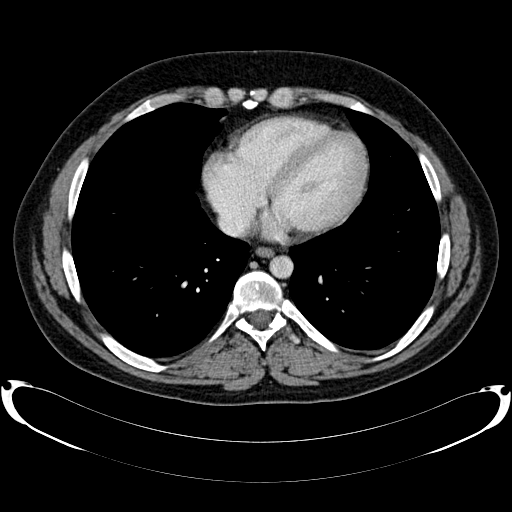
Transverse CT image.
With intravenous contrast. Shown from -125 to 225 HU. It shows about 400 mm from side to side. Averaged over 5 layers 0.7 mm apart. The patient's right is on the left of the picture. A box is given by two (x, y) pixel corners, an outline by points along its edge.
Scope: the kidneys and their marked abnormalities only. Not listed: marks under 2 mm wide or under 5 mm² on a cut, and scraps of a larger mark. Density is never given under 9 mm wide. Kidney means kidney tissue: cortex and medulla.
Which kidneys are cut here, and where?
The slice lies above the level of the kidneys, by roughly 10 cm; no kidney tissue is cut.
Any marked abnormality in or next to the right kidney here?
No.
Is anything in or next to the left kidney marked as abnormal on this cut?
No.